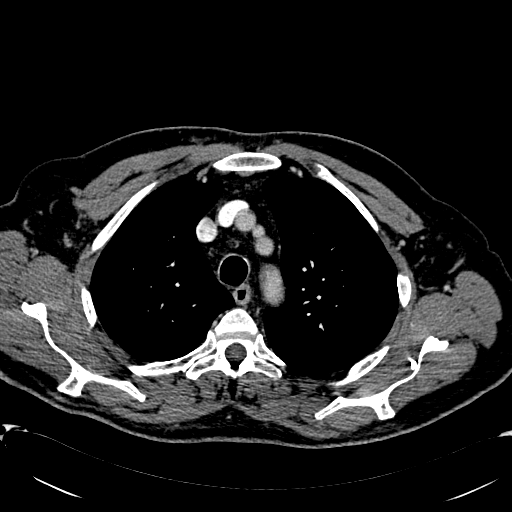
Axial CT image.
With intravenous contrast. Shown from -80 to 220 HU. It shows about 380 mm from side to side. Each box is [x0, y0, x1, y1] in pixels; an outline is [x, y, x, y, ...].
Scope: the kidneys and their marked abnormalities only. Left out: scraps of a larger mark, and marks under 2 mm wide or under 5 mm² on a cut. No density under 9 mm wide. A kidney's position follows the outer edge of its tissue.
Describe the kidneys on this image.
No kidney is on this slice, which lies about 23 cm above the level of the kidney.